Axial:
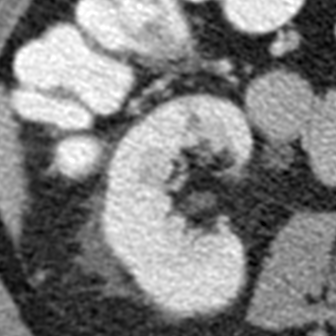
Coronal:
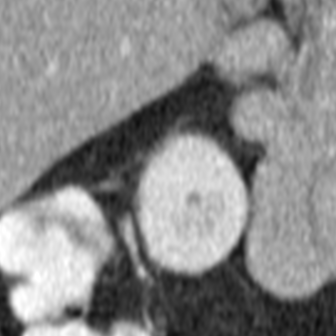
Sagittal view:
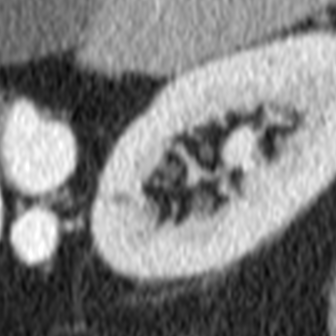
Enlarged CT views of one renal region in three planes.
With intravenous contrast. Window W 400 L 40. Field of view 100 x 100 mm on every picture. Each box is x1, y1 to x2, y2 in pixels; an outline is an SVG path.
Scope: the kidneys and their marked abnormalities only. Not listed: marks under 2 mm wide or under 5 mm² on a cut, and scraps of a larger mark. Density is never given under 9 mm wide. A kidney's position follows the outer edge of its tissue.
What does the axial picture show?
Right kidney tissue: x1=101 y1=90 x2=256 y2=317.
- Focal lesion of the right kidney, at x1=185 y1=113 x2=201 y2=133; under 5 mm on this cut.
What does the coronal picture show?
Right kidney x1=135 y1=132 x2=249 y2=280.
- Right renal focal lesion, at x1=185 y1=194 x2=200 y2=208; under 5 mm on this cut.
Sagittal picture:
The right renal parenchyma is at x1=88 y1=27 x2=335 y2=285 (partly outside the picture).
- Focal lesion of the right kidney, at x1=115 y1=194 x2=131 y2=208; under 5 mm on this cut.
The focal lesion at x1=185 y1=113 x2=201 y2=133 (axial), x1=185 y1=194 x2=200 y2=208 (coronal) and x1=115 y1=194 x2=131 y2=208 (sagittal) is one and the same: right kidney, under 5 mm on the axial cut.